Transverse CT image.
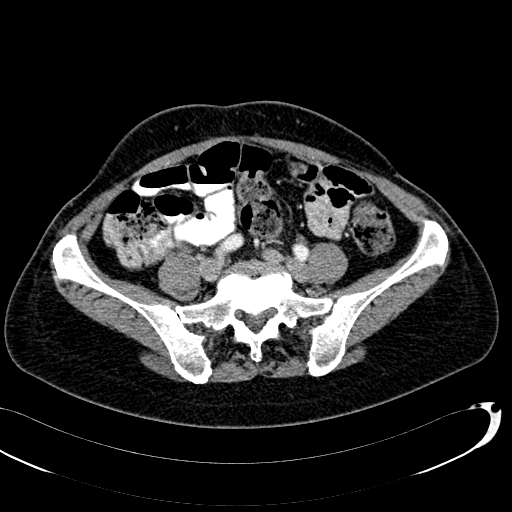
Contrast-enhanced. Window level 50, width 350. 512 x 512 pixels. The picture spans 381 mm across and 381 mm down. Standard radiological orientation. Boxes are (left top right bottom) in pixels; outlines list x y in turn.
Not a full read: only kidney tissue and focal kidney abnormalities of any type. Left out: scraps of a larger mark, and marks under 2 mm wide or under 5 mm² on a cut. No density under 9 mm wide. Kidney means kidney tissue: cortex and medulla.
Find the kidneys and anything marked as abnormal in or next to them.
The slice lies below the level of the kidneys, by roughly 6 cm; no kidney tissue is cut.